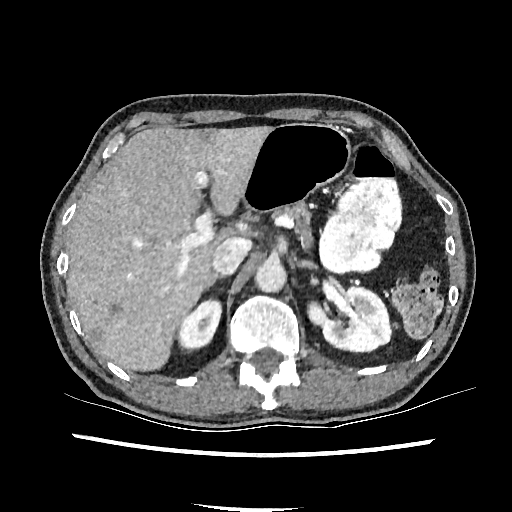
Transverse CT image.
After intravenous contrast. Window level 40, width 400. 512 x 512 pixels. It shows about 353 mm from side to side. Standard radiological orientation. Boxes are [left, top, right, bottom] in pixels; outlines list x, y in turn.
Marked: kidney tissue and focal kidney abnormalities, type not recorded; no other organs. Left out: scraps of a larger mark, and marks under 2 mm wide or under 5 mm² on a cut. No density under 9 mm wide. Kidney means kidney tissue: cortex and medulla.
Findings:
Right kidney [176, 298, 223, 350]; the slice crosses its upper third. Left kidney tissue: [307, 285, 393, 355], at the level of its middle third.
No focal lesion is recorded in either kidney on this cut.